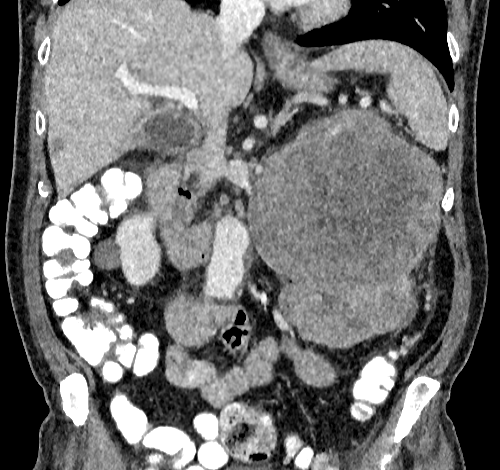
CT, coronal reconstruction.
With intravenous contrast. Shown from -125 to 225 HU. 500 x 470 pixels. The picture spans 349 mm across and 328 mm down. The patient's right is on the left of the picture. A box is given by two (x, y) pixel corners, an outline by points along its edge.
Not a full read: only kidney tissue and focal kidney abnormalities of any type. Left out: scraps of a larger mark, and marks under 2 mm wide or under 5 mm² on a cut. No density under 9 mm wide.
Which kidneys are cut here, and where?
Right kidney tissue: outline (139, 212) (148, 212) (153, 217) (152, 233) (158, 248) (159, 265) (155, 277) (147, 285) (135, 287) (129, 283) (125, 277) (125, 273) (123, 271) (121, 262) (121, 249) (114, 239) (116, 237) (120, 224) (126, 218) (129, 218). On the left, this cut meets only the lesion; it joins the kidney tissue on other slices.
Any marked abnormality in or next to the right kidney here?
Yes. 22 x 21 mm lesion of the right kidney, lateral part, at (94, 239)-(123, 272); about 40 HU inside, darker than the nearby kidney tissue (about 160 HU).
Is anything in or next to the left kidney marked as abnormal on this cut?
Yes. The left kidney has a lesion of 168 x 134 mm, outline (340, 109) (366, 109) (373, 111) (377, 117) (386, 120) (390, 124) (391, 129) (395, 134) (406, 142) (418, 146) (427, 152) (434, 162) (440, 167) (443, 179) (442, 198) (440, 200) (439, 233) (433, 248) (426, 253) (418, 267) (410, 275) (410, 277) (413, 279) (415, 284) (413, 287) (416, 304) (415, 316) (411, 319) (411, 323) (404, 329) (383, 332) (378, 335) (373, 335) (351, 345) (349, 348) (329, 347) (325, 344) (308, 340) (301, 335) (292, 322) (284, 318) (284, 313) (280, 307) (280, 292) (283, 288) (277, 279) (276, 273) (264, 261) (261, 254) (255, 246) (249, 210) (256, 180) (262, 176) (260, 173) (262, 171) (262, 160) (268, 156) (271, 156) (273, 153) (293, 142) (299, 136) (301, 131) (304, 130) (314, 120) (324, 119) (336, 115) (339, 113); mean about 55 HU.